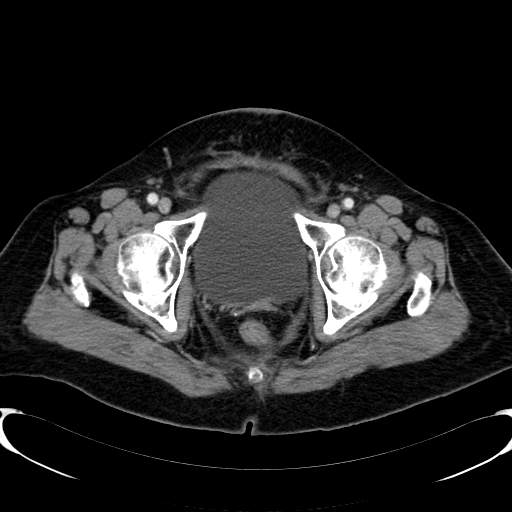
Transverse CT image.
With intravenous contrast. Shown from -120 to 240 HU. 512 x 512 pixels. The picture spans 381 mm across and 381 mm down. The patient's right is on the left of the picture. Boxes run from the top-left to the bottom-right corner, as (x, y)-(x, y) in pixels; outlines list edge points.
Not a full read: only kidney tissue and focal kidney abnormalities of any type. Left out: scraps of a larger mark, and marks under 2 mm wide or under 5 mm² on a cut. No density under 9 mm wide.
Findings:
The slice lies below the level of the kidneys, by about 16 cm; no kidney tissue is cut.